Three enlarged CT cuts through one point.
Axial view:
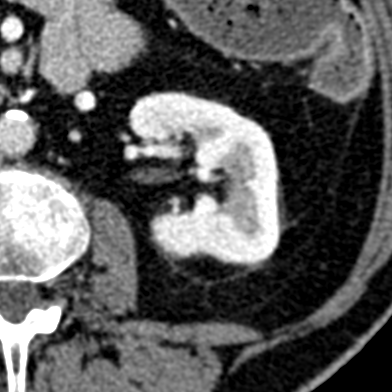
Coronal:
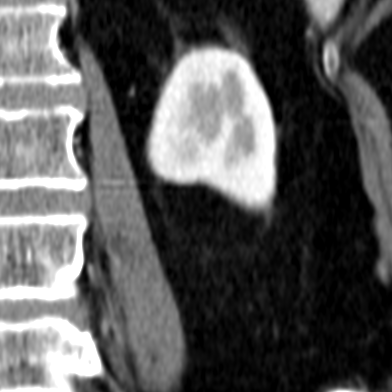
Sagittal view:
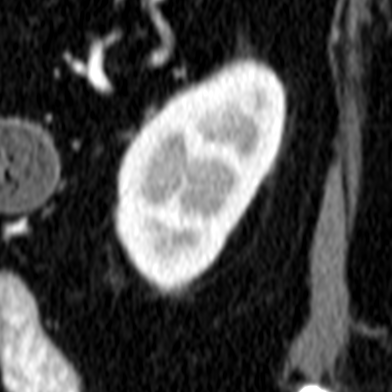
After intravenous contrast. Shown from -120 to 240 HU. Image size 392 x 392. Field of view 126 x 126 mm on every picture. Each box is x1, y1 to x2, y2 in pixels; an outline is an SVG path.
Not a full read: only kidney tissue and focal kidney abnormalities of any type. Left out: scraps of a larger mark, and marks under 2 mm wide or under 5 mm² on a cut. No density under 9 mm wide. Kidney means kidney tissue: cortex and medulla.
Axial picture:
Left kidney tissue: x1=126 y1=90 x2=284 y2=267, cut through its middle third.
The left kidney shows no marked focal abnormality here.
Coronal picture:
The left renal parenchyma is at x1=145 y1=44 x2=279 y2=208.
No focal abnormality is recorded in the left kidney on this cut.
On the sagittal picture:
Left kidney x1=113 y1=60 x2=288 y2=293.
No focal abnormality is recorded in the left kidney on this cut.